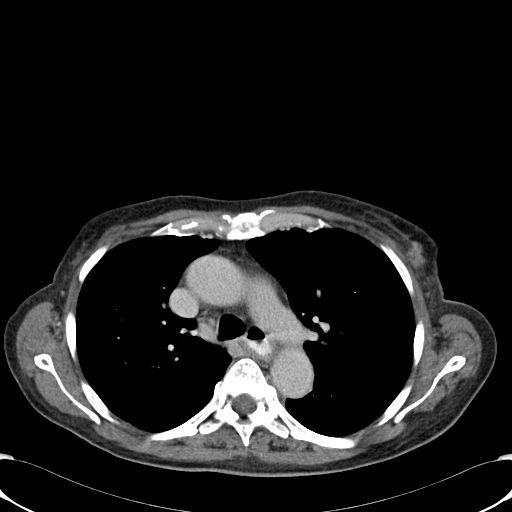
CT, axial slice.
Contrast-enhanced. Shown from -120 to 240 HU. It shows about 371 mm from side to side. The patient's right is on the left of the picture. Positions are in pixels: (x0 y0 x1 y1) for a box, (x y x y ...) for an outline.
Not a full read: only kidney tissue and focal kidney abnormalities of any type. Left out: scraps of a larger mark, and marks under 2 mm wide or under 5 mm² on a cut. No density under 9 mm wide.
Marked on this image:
The slice lies above the level of the kidneys, by roughly 21 cm; no kidney tissue is cut.